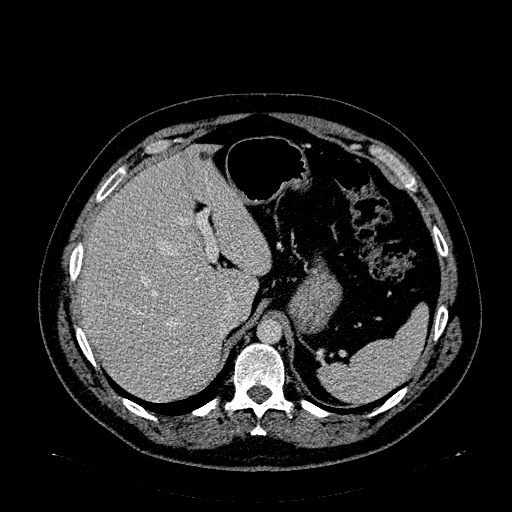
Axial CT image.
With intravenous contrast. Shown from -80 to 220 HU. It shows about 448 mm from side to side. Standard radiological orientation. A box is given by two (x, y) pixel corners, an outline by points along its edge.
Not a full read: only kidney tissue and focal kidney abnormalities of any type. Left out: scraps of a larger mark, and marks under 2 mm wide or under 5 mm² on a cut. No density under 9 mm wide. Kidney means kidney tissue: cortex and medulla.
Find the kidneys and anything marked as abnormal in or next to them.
This slice is less than 3 cm above the level of the kidneys and shows no kidney.